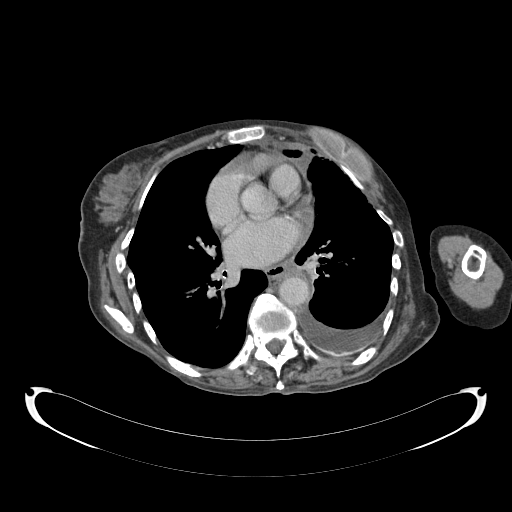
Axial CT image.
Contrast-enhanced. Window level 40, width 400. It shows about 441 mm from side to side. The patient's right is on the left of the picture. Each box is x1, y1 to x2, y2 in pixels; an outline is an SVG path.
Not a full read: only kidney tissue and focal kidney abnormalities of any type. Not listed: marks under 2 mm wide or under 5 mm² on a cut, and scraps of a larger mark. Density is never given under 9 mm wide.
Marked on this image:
The slice lies above the level of the kidneys, by roughly 8 cm; no kidney tissue is cut.